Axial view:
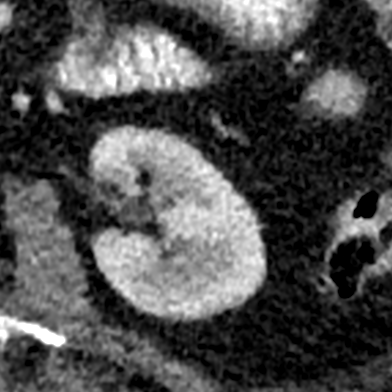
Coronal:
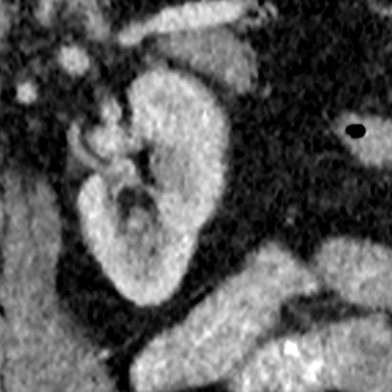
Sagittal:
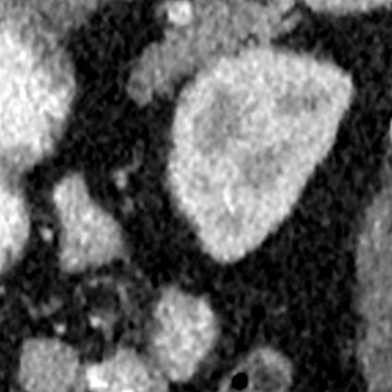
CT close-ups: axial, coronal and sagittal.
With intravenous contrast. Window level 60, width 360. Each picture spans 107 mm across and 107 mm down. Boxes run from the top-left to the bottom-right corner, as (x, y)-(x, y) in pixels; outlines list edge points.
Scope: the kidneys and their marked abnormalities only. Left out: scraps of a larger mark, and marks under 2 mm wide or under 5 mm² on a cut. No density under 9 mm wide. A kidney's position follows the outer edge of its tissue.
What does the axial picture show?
Left kidney tissue: outline (114, 128) (156, 130) (189, 144) (197, 152) (200, 152) (215, 170) (239, 191) (258, 223) (261, 240) (264, 244) (264, 260) (267, 269) (260, 284) (242, 302) (214, 316) (206, 316) (200, 319) (160, 319) (133, 305) (119, 292) (109, 276) (102, 271) (92, 250) (94, 241) (98, 237) (106, 232) (114, 232) (123, 236) (134, 234) (148, 242) (158, 245) (165, 236) (166, 216) (174, 206) (173, 199) (169, 195) (157, 191) (154, 175) (150, 172) (143, 171) (135, 177) (97, 177) (92, 174) (92, 150) (96, 142) (106, 132); the slice crosses its mid portion.
The left kidney shows no marked focal abnormality here.
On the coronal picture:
Left kidney tissue: outline (153, 72) (164, 72) (177, 76) (215, 96) (222, 113) (223, 132) (228, 141) (228, 151) (225, 157) (226, 179) (222, 192) (200, 233) (182, 281) (163, 301) (138, 303) (122, 293) (101, 271) (86, 240) (80, 223) (78, 206) (81, 187) (86, 178) (92, 174) (104, 174) (108, 178) (110, 194) (125, 212) (139, 217) (148, 216) (153, 212) (147, 189) (154, 178) (154, 159) (132, 134) (133, 111) (128, 99) (130, 89) (142, 77).
The left kidney shows no marked focal abnormality here.
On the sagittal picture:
Left kidney tissue: outline (244, 49) (277, 49) (287, 54) (333, 64) (351, 75) (355, 92) (344, 120) (327, 153) (285, 217) (256, 247) (234, 261) (226, 261) (217, 256) (202, 241) (172, 194) (171, 172) (167, 165) (167, 158) (173, 149) (174, 113) (182, 91) (206, 68).
No focal abnormality is marked in the left kidney on this image.